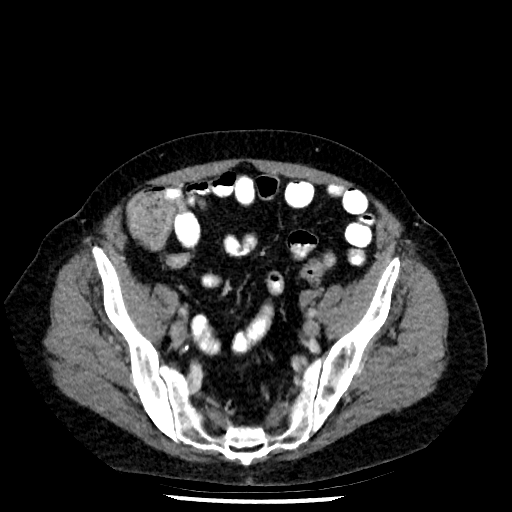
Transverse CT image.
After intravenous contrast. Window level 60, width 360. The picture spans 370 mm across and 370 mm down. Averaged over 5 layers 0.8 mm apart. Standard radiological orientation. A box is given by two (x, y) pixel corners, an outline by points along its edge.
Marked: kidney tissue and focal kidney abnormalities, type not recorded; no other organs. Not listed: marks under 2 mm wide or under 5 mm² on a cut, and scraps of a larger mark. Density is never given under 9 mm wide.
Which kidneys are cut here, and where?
The slice lies below the level of the kidneys, by about 7 cm; no kidney tissue is cut.
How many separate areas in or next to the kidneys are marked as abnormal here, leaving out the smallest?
None.